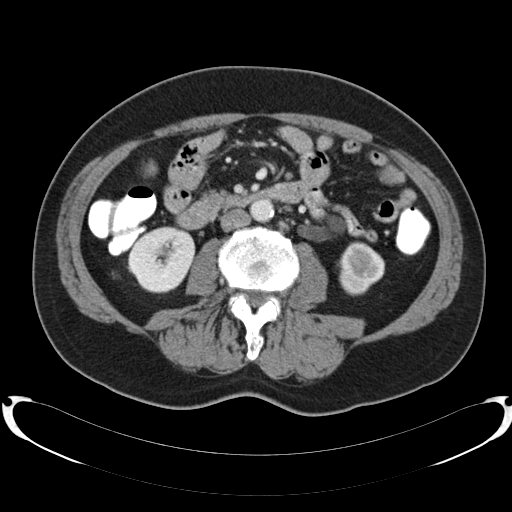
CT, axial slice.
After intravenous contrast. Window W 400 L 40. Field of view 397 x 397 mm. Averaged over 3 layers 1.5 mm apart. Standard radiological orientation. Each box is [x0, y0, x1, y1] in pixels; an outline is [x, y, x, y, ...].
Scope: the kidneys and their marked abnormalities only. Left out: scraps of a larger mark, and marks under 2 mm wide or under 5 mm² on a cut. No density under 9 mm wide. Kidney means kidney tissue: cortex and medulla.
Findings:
Right kidney tissue: [127, 225, 197, 294], at the level of its lower pole. The left renal parenchyma is at [337, 240, 387, 297], at the level of its lower pole.
No focal abnormality is marked in either kidney on this image.